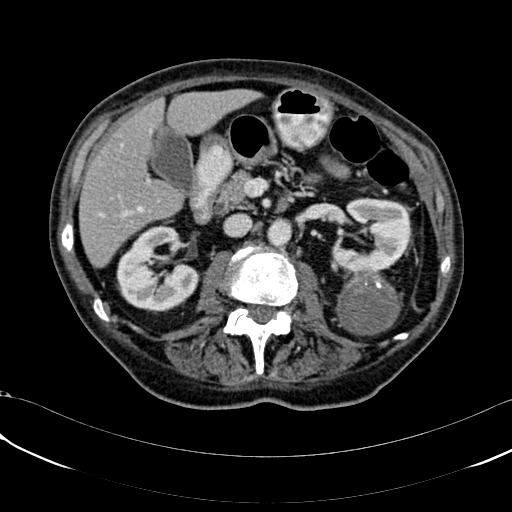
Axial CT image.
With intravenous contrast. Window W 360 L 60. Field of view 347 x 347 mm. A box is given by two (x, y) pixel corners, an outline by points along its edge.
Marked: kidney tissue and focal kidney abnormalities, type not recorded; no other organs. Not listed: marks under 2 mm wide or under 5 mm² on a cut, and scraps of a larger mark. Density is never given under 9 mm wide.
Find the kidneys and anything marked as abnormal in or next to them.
Right kidney tissue: (116, 224)-(200, 313), at the level of its mid portion. Left kidney tissue: outline (364, 199) (387, 200) (388, 202) (394, 202) (395, 204) (403, 208) (407, 213) (410, 222) (410, 243) (407, 245) (407, 249) (396, 262) (386, 270) (382, 271) (380, 274) (370, 270) (362, 270) (358, 272) (349, 280) (345, 272) (334, 260) (331, 249) (333, 247) (347, 247) (344, 249) (350, 251) (357, 251) (360, 253) (368, 253) (373, 248) (373, 238) (369, 231) (369, 226) (375, 221) (369, 221) (364, 226) (354, 220) (347, 211) (347, 208) (353, 203) (352, 202).
Focal lesion of the left kidney, posterior part, 45 x 44 mm, outline (361, 270) (371, 270) (378, 273) (393, 286) (399, 298) (399, 311) (393, 325) (389, 329) (374, 336) (353, 334) (349, 332) (339, 322) (336, 316) (336, 301) (342, 288) (357, 272); attenuation near 40 HU, lower than the kidney tissue beside it (about 150 HU).
No focal abnormality is marked in the right kidney on this image.